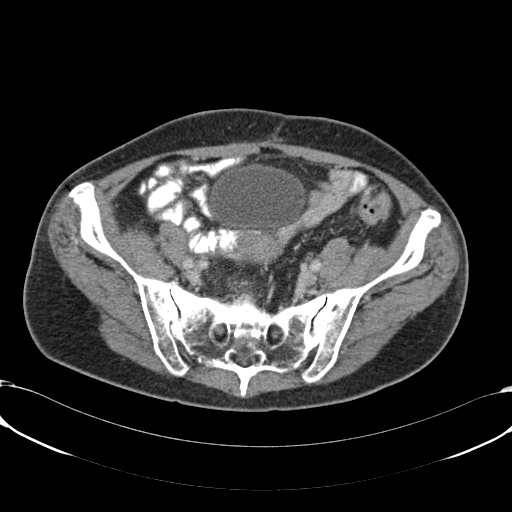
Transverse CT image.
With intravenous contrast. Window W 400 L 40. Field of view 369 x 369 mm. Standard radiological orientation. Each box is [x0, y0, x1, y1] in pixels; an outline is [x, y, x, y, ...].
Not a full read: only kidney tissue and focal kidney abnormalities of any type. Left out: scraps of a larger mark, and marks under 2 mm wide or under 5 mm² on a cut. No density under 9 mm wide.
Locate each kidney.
No kidney is on this slice, which lies about 9 cm below the level of the kidneys.
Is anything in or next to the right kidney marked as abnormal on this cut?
No.
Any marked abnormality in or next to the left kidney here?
No.